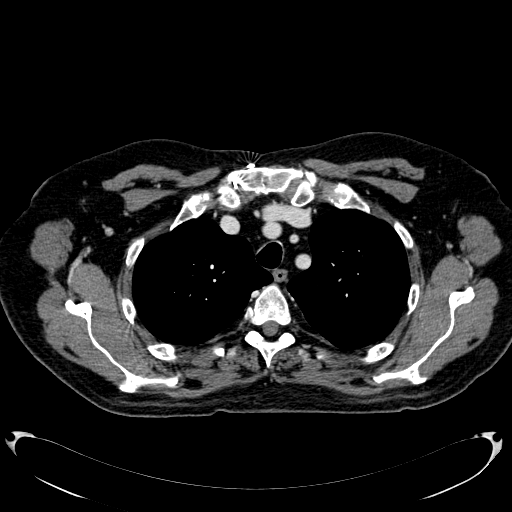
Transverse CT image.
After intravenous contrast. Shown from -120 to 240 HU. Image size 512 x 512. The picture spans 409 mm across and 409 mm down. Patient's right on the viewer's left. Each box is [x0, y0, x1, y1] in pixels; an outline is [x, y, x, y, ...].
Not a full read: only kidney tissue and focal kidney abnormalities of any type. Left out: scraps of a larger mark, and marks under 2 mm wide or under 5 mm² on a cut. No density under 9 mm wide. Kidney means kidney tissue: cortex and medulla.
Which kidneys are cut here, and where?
No kidney is on this slice, which lies roughly 20 cm above the level of the kidneys.
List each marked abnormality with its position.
None.